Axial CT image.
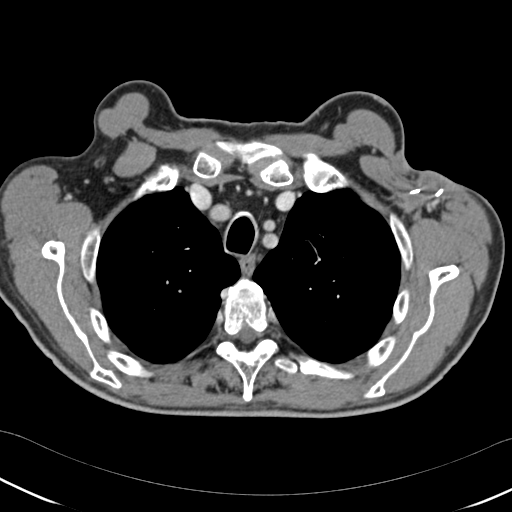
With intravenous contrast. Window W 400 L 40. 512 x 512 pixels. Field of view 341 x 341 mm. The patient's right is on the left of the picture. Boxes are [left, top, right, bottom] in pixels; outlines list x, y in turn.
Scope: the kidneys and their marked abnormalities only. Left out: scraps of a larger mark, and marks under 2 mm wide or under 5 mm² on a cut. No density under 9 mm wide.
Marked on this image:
No kidney is on this slice, which lies roughly 21 cm above the level of the kidneys.